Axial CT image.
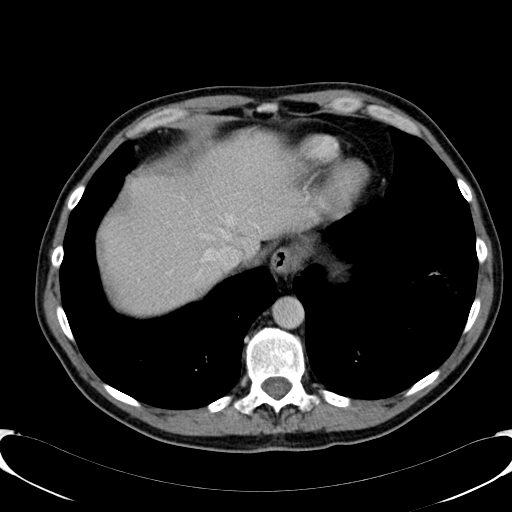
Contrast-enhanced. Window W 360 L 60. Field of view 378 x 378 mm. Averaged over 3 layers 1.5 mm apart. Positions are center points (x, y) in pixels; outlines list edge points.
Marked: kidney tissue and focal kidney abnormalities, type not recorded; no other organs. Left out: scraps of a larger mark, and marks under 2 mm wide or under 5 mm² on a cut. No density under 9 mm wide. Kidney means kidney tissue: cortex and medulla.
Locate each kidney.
The slice lies above the level of the kidney, by roughly 5 cm; no kidney tissue is cut.
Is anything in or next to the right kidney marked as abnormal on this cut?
No.
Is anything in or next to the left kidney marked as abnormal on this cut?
No.